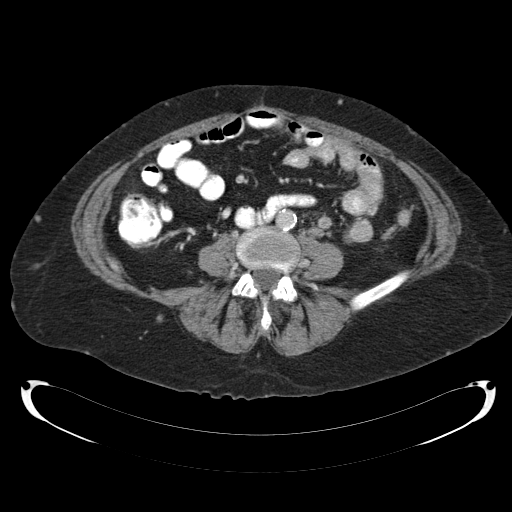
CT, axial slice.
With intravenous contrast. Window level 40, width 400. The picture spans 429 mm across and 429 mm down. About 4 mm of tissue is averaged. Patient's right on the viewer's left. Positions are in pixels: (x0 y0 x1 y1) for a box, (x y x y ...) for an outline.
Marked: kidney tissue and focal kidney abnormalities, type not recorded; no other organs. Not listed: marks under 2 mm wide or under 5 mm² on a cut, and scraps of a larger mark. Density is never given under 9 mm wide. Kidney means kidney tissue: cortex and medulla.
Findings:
No kidney is on this slice, which lies less than 3 cm below the level of the kidney.